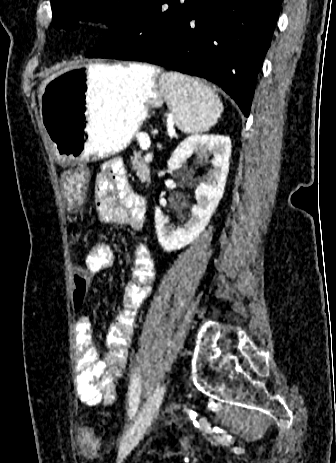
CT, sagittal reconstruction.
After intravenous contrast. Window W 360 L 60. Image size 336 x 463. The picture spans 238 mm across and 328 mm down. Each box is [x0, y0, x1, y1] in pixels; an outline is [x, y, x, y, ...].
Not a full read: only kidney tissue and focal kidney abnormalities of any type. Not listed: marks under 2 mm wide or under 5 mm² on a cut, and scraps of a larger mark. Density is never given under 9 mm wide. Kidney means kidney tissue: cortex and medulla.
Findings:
Left kidney tissue: [152, 132, 233, 251].